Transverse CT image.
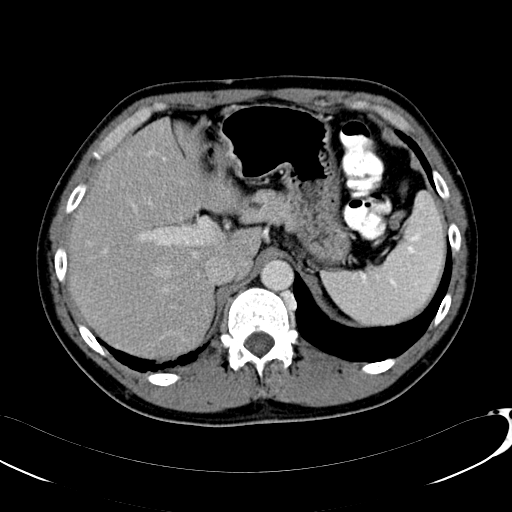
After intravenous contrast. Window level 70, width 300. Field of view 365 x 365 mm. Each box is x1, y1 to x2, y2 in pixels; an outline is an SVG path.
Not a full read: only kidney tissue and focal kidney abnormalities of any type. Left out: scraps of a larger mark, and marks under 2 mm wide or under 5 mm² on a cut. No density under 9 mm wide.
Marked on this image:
The slice lies above the level of the kidneys, by less than 3 cm; no kidney tissue is cut.